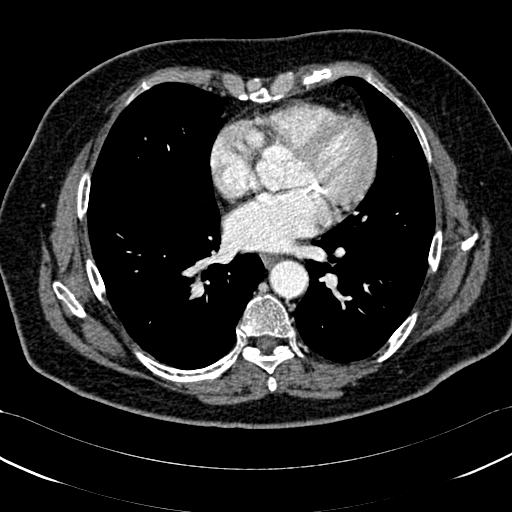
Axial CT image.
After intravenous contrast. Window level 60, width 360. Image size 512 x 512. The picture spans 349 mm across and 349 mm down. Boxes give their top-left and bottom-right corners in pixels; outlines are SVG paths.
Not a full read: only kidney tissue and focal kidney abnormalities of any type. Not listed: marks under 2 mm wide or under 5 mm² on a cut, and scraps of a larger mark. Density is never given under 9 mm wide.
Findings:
This slice is about 8 cm above the level of the kidneys and shows no kidney.